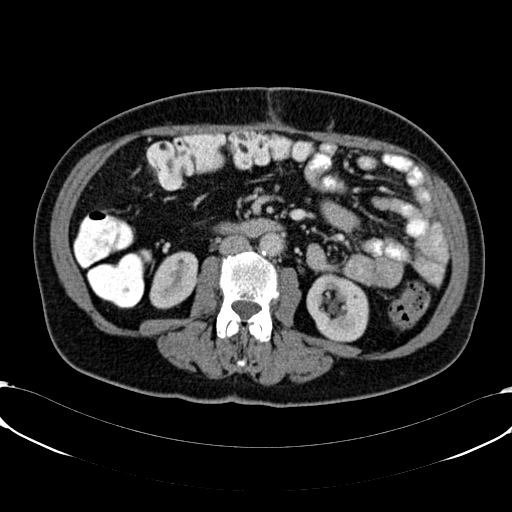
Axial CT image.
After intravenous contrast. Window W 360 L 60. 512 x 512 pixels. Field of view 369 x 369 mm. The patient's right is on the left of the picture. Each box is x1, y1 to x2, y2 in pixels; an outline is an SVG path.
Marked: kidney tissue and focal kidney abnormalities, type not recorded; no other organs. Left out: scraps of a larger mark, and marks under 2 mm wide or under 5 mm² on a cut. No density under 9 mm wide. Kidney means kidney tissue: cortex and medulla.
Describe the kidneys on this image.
Right kidney tissue: x1=148 y1=250 x2=200 y2=311, cut through its lower pole. Left kidney x1=304 y1=272 x2=371 y2=345; the slice crosses its lower pole.
Right renal abnormality, at x1=177 y1=258 x2=184 y2=265; under 5 mm on this cut.